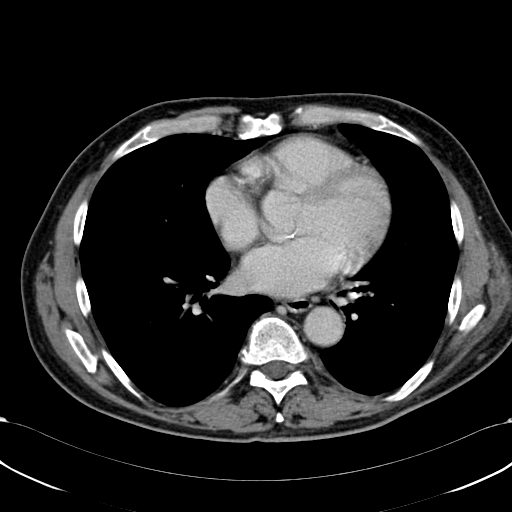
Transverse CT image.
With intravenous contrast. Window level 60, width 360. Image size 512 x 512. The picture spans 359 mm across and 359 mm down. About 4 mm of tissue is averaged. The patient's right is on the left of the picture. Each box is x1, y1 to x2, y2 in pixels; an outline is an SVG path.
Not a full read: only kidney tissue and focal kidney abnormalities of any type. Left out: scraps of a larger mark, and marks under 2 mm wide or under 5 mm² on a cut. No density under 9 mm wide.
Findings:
No kidney is on this slice, which lies about 12 cm above the level of the kidneys.